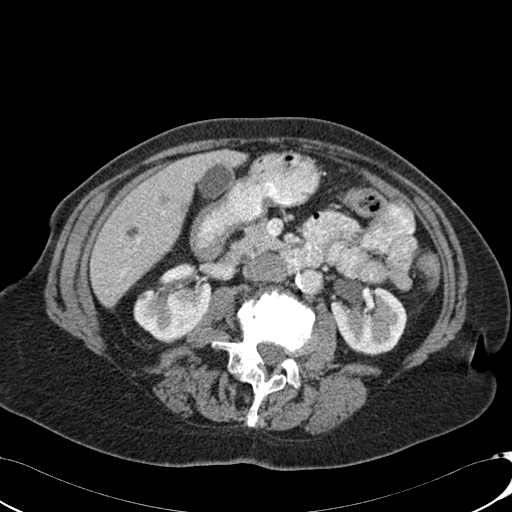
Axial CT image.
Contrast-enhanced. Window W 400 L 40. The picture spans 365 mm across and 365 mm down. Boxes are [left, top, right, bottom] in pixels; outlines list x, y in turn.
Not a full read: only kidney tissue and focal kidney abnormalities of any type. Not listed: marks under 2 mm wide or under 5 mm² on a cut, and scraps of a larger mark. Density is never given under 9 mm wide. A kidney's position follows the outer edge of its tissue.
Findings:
The right renal parenchyma is at [133, 283, 212, 343], at the level of its middle third. The left renal parenchyma is at [330, 286, 408, 357].
6 x 4 mm abnormality of the right kidney, anterolateral part, at [138, 292, 149, 300].
No focal abnormality is marked in the left kidney on this image.